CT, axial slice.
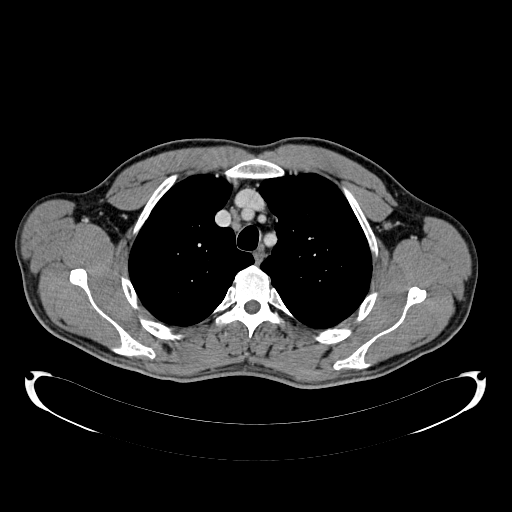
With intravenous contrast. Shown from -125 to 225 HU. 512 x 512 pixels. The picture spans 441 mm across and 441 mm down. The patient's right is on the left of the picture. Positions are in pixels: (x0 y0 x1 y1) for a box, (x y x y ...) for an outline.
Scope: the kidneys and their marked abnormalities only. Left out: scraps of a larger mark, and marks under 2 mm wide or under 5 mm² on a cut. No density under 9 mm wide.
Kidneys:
The slice lies above the level of the kidneys, by roughly 24 cm; no kidney tissue is cut.